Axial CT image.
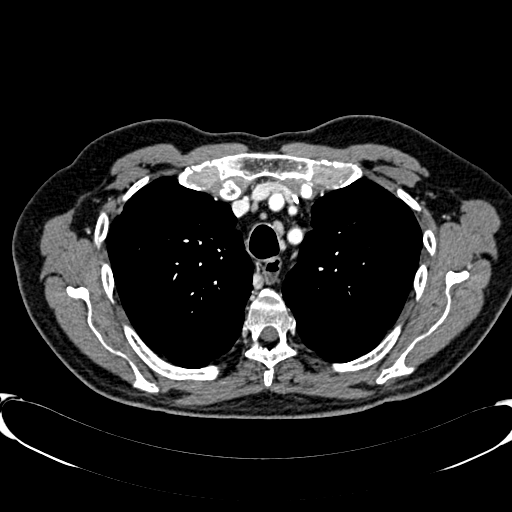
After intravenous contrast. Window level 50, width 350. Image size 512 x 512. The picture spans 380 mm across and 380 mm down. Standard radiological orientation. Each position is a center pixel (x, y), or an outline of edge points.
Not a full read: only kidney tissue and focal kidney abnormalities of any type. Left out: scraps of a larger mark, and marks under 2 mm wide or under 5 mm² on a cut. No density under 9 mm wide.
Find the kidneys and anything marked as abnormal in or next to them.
The slice lies above the level of the kidneys, by roughly 24 cm; no kidney tissue is cut.